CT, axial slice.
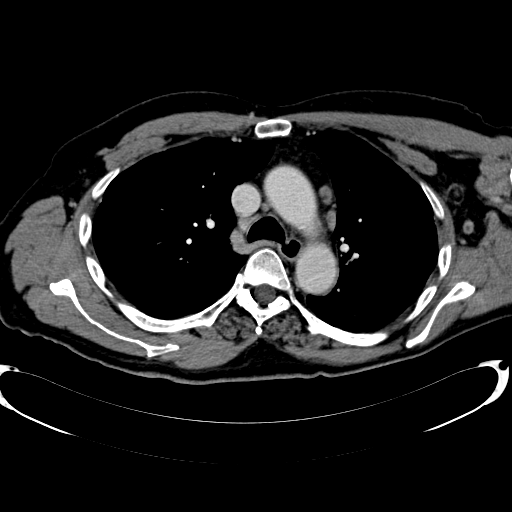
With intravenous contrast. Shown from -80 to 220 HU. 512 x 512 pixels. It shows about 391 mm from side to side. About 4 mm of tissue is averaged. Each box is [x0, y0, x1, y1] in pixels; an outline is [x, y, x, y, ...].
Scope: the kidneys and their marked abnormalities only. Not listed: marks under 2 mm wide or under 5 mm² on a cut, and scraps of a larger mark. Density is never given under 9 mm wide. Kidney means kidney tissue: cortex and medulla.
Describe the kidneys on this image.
The slice lies above the level of the kidneys, by about 20 cm; no kidney tissue is cut.